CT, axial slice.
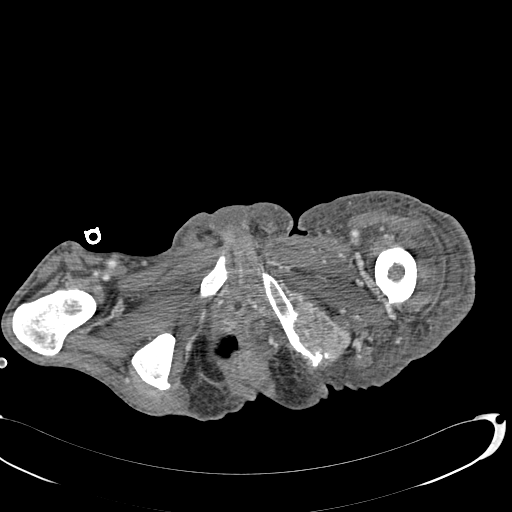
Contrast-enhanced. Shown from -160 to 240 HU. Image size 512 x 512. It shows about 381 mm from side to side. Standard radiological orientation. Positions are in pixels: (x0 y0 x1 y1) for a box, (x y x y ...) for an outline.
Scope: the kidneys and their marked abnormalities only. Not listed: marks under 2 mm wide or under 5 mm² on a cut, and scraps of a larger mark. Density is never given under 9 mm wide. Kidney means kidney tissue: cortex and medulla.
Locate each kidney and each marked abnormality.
The slice lies below the level of the kidney, by roughly 17 cm; no kidney tissue is cut.